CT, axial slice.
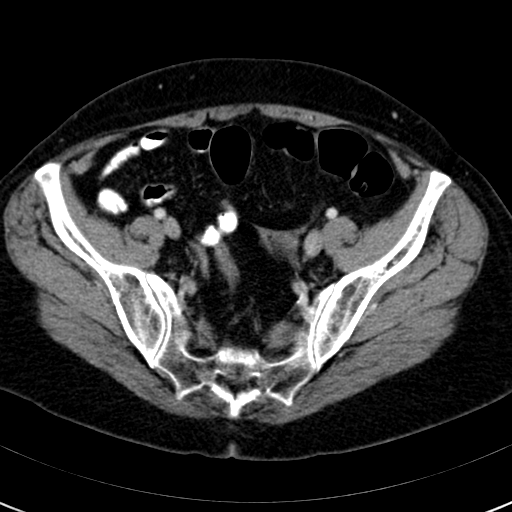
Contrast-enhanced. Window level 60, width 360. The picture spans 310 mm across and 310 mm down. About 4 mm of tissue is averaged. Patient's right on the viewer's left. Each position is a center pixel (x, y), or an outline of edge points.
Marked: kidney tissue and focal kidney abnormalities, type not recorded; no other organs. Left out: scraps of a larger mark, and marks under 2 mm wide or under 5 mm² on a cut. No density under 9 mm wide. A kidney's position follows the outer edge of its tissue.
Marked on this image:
The slice lies below the level of the kidneys, by roughly 13 cm; no kidney tissue is cut.